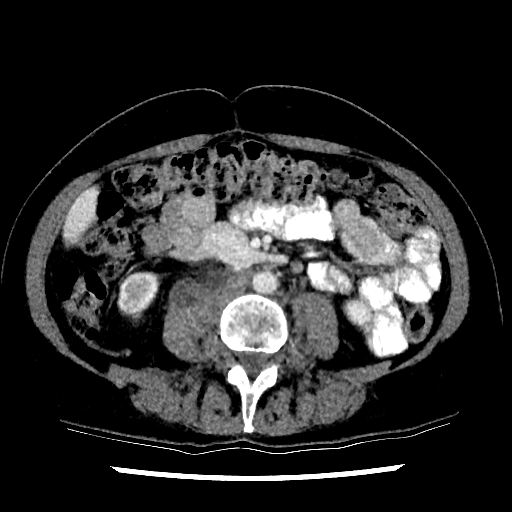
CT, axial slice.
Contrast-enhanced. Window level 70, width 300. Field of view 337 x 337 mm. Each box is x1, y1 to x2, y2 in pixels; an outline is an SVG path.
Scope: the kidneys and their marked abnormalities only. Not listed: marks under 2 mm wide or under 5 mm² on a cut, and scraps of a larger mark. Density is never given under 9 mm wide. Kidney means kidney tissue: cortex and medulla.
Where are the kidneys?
Right kidney x1=117 y1=270 x2=162 y2=324; the slice crosses its lower pole. Left kidney x1=341 y1=297 x2=371 y2=329, at the level of its lower pole.
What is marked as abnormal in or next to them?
No focal abnormality is marked in either kidney on this image.